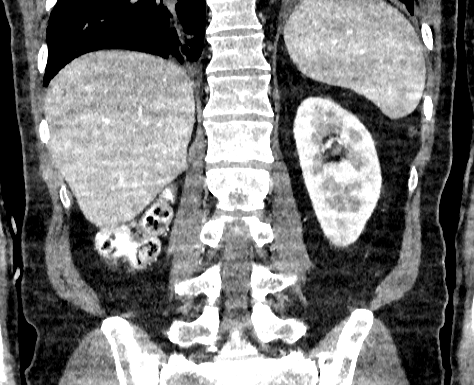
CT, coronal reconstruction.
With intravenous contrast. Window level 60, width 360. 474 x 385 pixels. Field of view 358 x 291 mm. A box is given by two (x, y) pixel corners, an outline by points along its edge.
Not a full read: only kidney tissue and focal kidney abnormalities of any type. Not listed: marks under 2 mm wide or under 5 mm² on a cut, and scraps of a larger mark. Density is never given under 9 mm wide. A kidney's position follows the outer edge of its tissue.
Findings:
There is no right kidney. Left kidney (293, 95)-(383, 248).
No focal lesion is recorded in the left kidney on this cut.